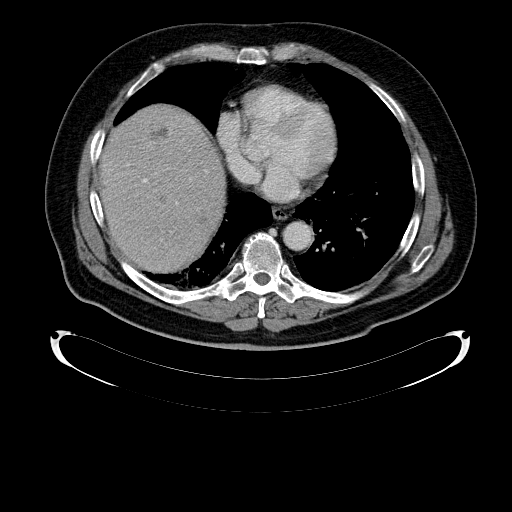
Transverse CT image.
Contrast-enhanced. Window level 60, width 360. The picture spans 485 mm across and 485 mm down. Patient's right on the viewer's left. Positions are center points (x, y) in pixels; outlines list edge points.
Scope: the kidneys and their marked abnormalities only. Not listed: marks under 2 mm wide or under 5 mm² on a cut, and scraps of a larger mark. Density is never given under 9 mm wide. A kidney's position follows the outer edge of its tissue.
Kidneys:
No kidney is on this slice, which lies about 9 cm above the level of the kidneys.